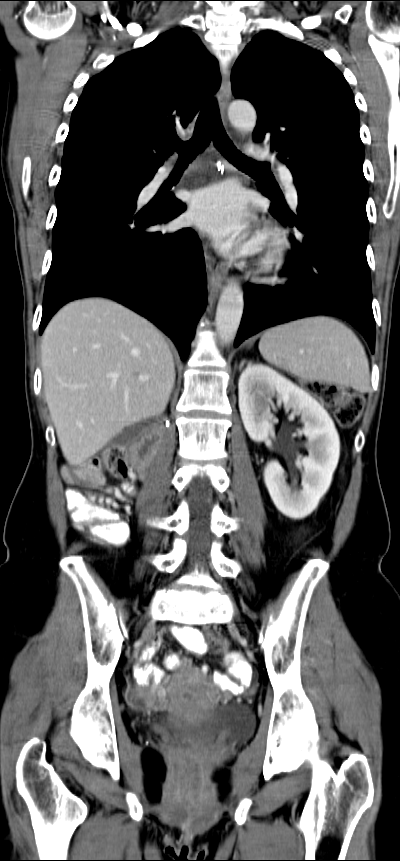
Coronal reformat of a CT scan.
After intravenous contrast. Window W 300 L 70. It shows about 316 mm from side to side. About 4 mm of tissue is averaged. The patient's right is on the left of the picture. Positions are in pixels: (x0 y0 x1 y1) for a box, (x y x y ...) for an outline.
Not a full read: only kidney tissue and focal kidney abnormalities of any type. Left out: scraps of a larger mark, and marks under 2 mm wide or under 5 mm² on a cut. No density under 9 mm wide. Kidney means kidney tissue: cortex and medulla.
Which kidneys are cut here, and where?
The right renal fossa holds no kidney. The left renal parenchyma is at (237 364 342 520).
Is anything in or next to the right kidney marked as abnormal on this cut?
No.
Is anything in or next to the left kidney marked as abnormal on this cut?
None to list on this cut.